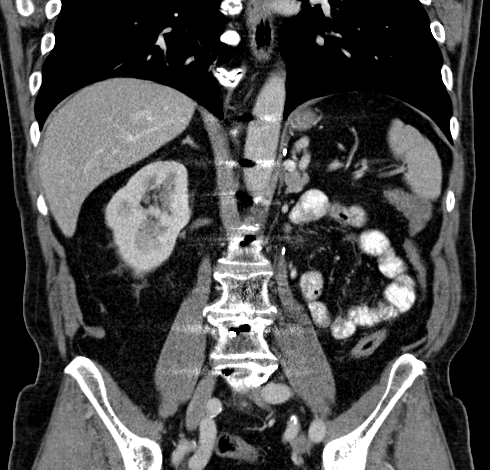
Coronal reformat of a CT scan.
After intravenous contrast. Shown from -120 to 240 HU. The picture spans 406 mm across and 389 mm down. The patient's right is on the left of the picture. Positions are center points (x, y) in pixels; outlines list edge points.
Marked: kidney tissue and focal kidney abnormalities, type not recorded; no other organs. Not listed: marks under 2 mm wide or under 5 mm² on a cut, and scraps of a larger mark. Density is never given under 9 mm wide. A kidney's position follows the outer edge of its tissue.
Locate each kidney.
Right kidney tissue: outline (159, 159) (175, 161) (181, 164) (187, 172) (187, 186) (189, 189) (189, 208) (191, 216) (187, 221) (188, 223) (180, 232) (165, 262) (159, 268) (144, 274) (138, 274) (119, 257) (111, 228) (106, 222) (106, 211) (107, 206) (119, 189) (128, 184) (134, 175) (142, 168). No left kidney on this image.
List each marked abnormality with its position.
None to list on this cut.